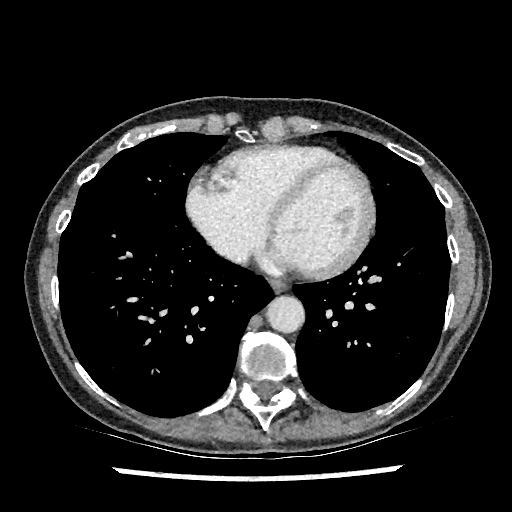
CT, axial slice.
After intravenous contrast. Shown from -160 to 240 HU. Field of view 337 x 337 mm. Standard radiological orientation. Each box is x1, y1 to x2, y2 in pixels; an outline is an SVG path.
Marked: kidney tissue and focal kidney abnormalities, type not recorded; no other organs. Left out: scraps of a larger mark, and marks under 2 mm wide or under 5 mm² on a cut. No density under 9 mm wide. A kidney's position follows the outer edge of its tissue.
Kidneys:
No kidney is on this slice, which lies roughly 8 cm above the level of the kidneys.